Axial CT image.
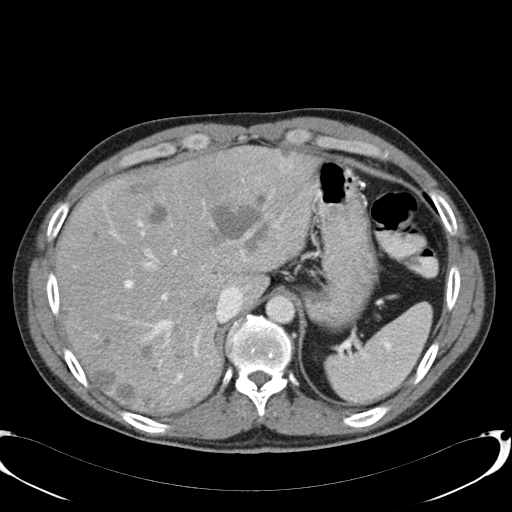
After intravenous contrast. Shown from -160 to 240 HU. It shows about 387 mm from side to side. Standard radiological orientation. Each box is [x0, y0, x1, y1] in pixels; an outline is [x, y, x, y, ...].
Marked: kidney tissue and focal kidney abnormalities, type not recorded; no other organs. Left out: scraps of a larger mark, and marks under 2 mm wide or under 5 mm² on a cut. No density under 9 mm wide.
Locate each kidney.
The slice lies above the level of the kidney, by less than 3 cm; no kidney tissue is cut.
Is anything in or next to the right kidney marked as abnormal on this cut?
No.
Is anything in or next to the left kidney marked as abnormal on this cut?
No.